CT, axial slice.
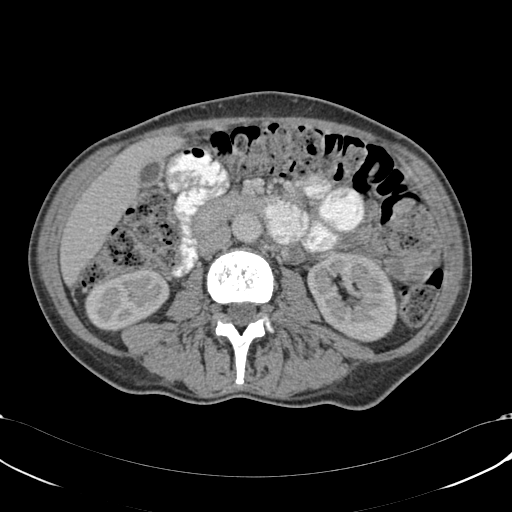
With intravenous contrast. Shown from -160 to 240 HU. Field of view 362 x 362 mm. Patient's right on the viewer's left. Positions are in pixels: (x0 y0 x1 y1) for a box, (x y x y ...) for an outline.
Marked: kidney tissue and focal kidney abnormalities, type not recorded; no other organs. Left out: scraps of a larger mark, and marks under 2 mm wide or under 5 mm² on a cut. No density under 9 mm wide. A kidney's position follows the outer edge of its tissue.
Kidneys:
Right kidney tissue: outline (140 270 152 271 159 275 166 282 169 288 169 295 167 299 157 311 139 323 120 330 107 330 98 327 90 319 86 309 87 298 90 292 97 285 105 281 111 280 113 278 121 278 130 274 131 272 136 272), at the level of its lower third. Left kidney tissue: outline (333 253 362 255 376 261 385 273 392 287 396 314 393 326 389 332 382 338 372 342 360 342 354 340 333 328 326 321 318 308 318 305 312 295 311 290 308 288 307 278 309 268 311 269 322 262).
| Finding and side | Description | Size on this cut | Attenuation | Position |
|---|---|---|---|---|
| lesion, left kidney | only its edge is cut here | - | - | (326 272 332 279) |
The right kidney shows no marked lesion here.